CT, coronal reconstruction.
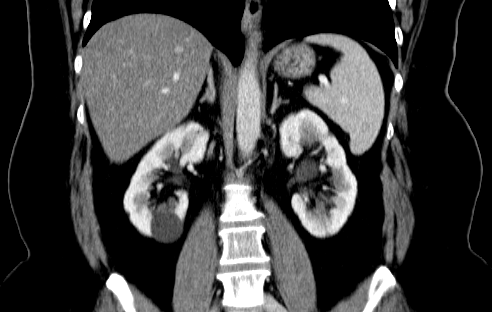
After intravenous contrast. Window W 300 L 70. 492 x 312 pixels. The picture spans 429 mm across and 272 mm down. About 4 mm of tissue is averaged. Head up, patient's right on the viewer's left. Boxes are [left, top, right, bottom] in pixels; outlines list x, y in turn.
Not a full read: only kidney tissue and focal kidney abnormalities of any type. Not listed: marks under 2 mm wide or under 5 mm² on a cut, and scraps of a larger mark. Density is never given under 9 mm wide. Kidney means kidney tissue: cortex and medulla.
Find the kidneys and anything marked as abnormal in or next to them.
Right kidney tissue: outline [190, 122, 196, 122, 203, 126, 208, 134, 206, 149, 202, 160, 195, 163, 185, 160, 181, 156, 174, 154, 165, 161, 164, 166, 158, 171, 150, 190, 150, 203, 152, 205, 156, 205, 160, 203, 171, 203, 173, 200, 177, 198, 177, 192, 185, 192, 188, 198, 188, 206, 183, 220, 168, 208, 160, 212, 156, 212, 151, 216, 151, 234, 146, 234, 138, 229, 131, 221, 125, 207, 125, 195, 130, 185, 131, 179, 144, 156, 163, 135, 171, 130, 186, 125]. Left kidney tissue: outline [303, 109, 309, 109, 315, 112, 326, 123, 330, 133, 335, 136, 343, 148, 346, 163, 350, 167, 352, 173, 357, 180, 357, 195, 351, 215, 348, 217, 345, 224, 336, 234, 326, 236, 323, 238, 313, 236, 300, 222, 298, 216, 292, 208, 292, 197, 295, 194, 300, 194, 305, 197, 307, 207, 311, 210, 312, 210, 315, 207, 317, 202, 321, 202, 328, 211, 332, 206, 332, 198, 335, 194, 335, 185, 331, 168, 326, 163, 326, 155, 324, 148, 319, 142, 316, 142, 312, 145, 305, 145, 298, 155, 294, 157, 288, 157, 284, 155, 281, 146, 281, 126, 283, 121, 290, 115, 295, 114].
[{"finding": "focal lesion", "kidney": "right", "site": "medial lower pole", "size": "32 x 29 mm", "density": "mean about 10 HU, near water density, hypodense to the adjacent parenchyma (145 HU)", "location": "[150, 209, 184, 245]"},
{"finding": "area marked in the renal sinus", "kidney": "left", "density": "about 15 HU inside, near water density", "notes": "possibly part of the collecting system rather than a lesion", "location": "[295, 160, 319, 181]"}]